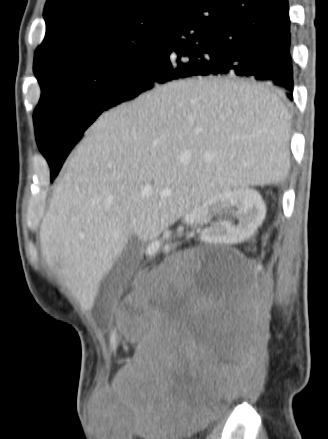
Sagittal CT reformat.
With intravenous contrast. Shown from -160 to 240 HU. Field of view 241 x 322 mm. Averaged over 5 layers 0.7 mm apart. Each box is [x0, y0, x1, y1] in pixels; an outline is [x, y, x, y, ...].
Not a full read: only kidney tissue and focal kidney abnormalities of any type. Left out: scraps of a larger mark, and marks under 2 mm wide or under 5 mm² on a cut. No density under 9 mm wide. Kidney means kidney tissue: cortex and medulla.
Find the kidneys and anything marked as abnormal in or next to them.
Right kidney tissue: outline [239, 189, 254, 190, 258, 192, 266, 203, 266, 218, 261, 224, 259, 231, 252, 239, 241, 243, 204, 243, 201, 237, 202, 233, 223, 231, 225, 227, 233, 225, 236, 222, 236, 220, 229, 218, 228, 214, 225, 211, 220, 211, 196, 219, 194, 221, 186, 221, 185, 220, 188, 212, 195, 208, 199, 208, 204, 202, 213, 196, 217, 196, 225, 192].
No lesion is recorded in the right kidney on this cut.